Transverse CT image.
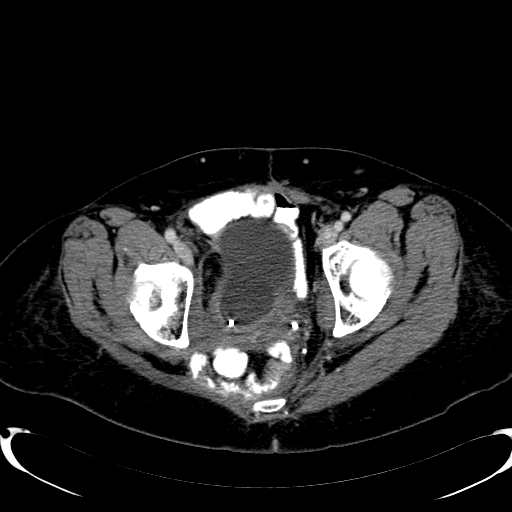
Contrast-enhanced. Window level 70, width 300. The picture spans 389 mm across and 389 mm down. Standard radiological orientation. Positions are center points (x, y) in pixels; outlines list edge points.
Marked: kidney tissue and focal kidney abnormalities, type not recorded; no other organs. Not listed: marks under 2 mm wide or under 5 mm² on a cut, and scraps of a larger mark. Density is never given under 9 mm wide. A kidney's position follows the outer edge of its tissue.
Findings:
The slice lies below the level of the kidneys, by roughly 16 cm; no kidney tissue is cut.